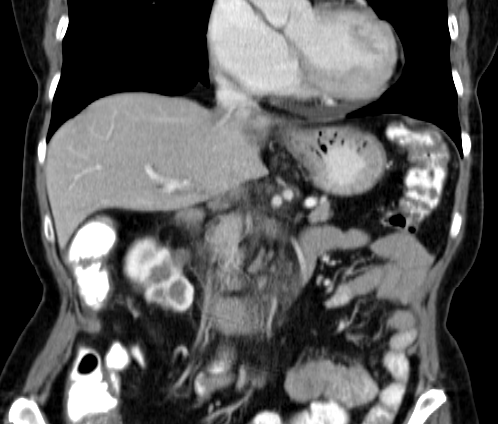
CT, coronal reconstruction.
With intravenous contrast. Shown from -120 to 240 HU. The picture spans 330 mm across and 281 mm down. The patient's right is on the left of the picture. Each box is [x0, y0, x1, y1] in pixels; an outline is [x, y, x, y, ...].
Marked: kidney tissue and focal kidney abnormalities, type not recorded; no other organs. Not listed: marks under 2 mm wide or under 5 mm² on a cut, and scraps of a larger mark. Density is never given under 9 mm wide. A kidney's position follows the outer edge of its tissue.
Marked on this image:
Right kidney tissue: outline [146, 240, 151, 240, 155, 244, 165, 247, 170, 252, 174, 252, 178, 249, 190, 250, 189, 261, 180, 269, 182, 273, 194, 286, 193, 301, 190, 307, 186, 310, 182, 312, 173, 312, 167, 307, 148, 301, 142, 290, 129, 278, 127, 268, 127, 255, 134, 245]. The left kidney is not seen on this cut.
No lesion is recorded in the right kidney on this cut.